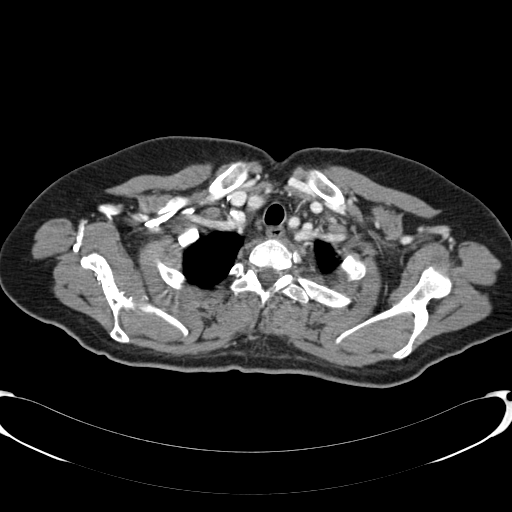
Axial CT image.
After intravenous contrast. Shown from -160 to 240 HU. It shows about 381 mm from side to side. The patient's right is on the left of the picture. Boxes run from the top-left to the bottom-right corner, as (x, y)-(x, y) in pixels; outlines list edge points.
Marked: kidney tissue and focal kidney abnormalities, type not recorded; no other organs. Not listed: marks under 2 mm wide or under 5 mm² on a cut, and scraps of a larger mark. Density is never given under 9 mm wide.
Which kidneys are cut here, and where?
No kidney is on this slice, which lies roughly 19 cm above the level of the kidneys.
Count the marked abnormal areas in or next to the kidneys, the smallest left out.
None.